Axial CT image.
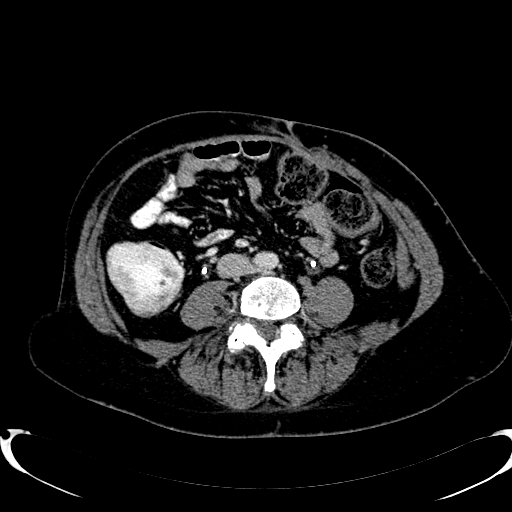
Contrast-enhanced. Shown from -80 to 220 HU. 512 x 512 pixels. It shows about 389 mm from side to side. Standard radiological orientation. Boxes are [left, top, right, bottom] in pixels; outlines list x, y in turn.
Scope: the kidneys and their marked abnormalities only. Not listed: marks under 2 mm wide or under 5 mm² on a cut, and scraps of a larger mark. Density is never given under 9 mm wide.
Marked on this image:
No kidney is on this slice, which lies roughly 3 cm below the level of the kidneys.